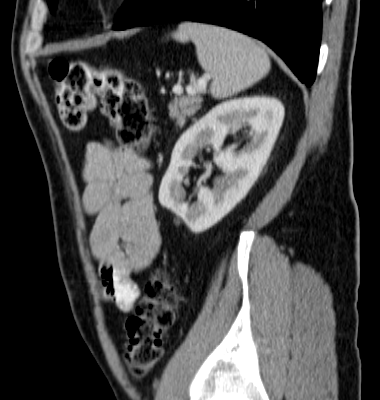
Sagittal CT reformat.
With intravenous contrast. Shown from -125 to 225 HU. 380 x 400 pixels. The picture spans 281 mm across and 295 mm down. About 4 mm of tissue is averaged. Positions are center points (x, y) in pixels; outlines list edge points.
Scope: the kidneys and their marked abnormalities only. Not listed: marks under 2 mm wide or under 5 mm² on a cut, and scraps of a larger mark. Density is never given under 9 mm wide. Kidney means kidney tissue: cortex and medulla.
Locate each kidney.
Left kidney tissue: outline (245, 98) (270, 98) (282, 104) (285, 109) (285, 115) (282, 125) (280, 127) (278, 138) (275, 141) (268, 161) (259, 177) (240, 203) (213, 227) (209, 228) (205, 232) (195, 234) (190, 231) (188, 227) (171, 211) (165, 207) (162, 207) (159, 202) (158, 192) (163, 177) (170, 164) (172, 151) (180, 136) (194, 122) (205, 116) (223, 102).
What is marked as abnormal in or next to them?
Focal lesion of the left kidney, at center (177, 222); only its edge is cut here.